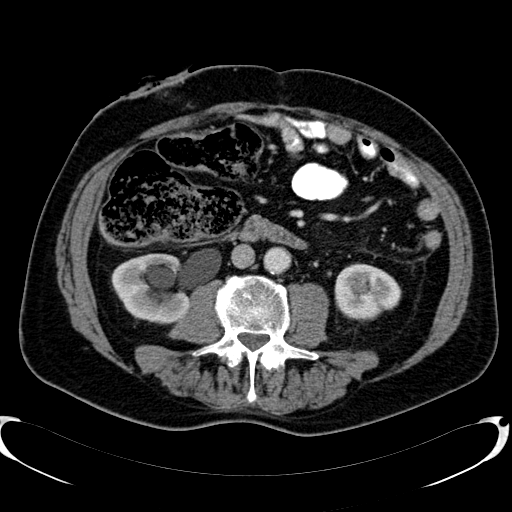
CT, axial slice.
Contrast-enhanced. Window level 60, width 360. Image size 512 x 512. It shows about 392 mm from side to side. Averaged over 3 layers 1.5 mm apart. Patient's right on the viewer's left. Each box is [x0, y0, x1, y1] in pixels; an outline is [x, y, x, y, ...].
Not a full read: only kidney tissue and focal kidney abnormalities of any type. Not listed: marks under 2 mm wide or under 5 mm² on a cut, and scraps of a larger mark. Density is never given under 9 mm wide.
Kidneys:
Right kidney tissue: outline [149, 254, 167, 254, 175, 257, 179, 261, 179, 268, 176, 270, 172, 270, 169, 266, 164, 264, 151, 266, 142, 275, 141, 279, 149, 287, 150, 295, 153, 296, 155, 299, 158, 299, 160, 302, 166, 298, 169, 298, 172, 295, 177, 294, 179, 291, 183, 291, 188, 296, 189, 306, 188, 311, 185, 313, 182, 319, 173, 321, 172, 323, 168, 324, 157, 323, 156, 321, 138, 319, 125, 308, 123, 301, 116, 293, 114, 286, 112, 285, 112, 274, 114, 273, 115, 269, 129, 260, 136, 259, 137, 257]. Left kidney tissue: outline [354, 264, 371, 265, 389, 274, 396, 281, 401, 290, 401, 298, 398, 301, 397, 306, 395, 306, 391, 310, 382, 310, 371, 319, 354, 319, 353, 317, 345, 315, 337, 306, 336, 282, 338, 274, 347, 266], cut through its lower pole.
No abnormality is recorded in either kidney on this cut.